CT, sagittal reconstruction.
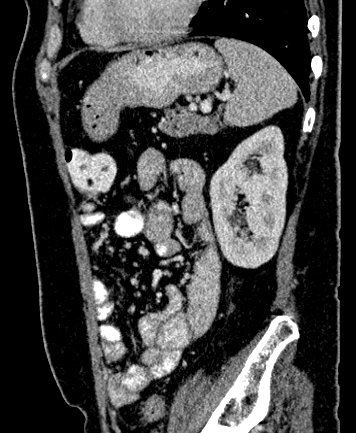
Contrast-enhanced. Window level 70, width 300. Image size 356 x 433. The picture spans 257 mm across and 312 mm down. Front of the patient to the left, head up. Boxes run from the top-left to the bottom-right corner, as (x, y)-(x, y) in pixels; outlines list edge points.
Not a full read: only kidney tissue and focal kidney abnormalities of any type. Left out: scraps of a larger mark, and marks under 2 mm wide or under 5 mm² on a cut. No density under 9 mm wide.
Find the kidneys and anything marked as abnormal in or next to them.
Left kidney (208, 123)-(290, 270).
The left kidney shows no marked focal abnormality here.